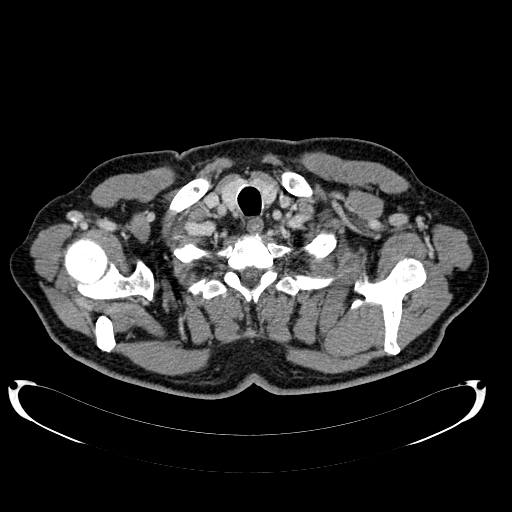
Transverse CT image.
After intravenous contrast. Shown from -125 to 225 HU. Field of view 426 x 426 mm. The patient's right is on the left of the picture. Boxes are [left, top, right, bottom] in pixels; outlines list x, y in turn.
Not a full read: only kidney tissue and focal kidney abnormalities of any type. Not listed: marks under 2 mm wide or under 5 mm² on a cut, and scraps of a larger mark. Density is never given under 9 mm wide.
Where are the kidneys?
No kidney is on this slice, which lies about 27 cm above the level of the kidneys.
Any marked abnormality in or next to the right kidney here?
No.
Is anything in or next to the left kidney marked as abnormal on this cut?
No.